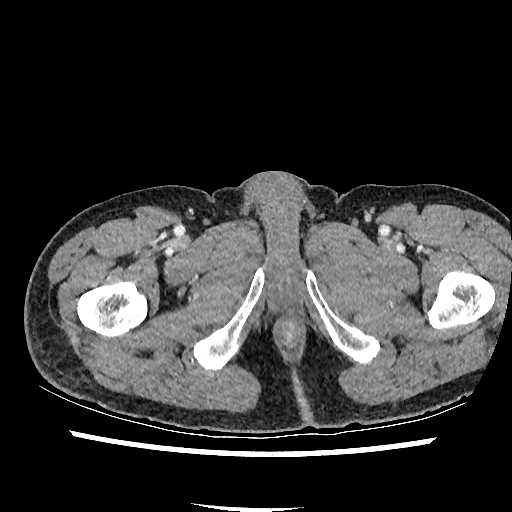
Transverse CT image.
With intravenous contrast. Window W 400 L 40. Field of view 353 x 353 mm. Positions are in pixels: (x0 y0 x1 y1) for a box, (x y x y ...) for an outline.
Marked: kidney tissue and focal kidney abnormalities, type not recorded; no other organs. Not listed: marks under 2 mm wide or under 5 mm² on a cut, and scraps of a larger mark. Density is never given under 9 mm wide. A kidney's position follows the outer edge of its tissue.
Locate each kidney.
No kidney is on this slice, which lies about 24 cm below the level of the kidneys.
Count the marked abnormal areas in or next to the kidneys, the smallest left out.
None.